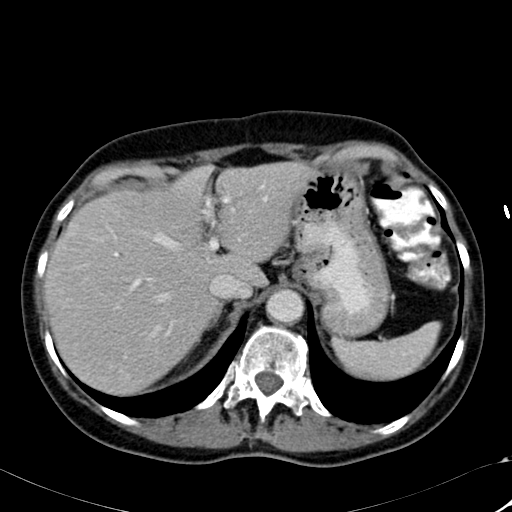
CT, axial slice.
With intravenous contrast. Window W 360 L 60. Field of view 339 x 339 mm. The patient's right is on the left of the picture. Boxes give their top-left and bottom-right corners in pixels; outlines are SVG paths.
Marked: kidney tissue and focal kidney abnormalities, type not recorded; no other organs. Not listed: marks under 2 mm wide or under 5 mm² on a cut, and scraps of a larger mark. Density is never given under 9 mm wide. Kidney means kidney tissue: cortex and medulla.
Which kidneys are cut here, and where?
No kidney is on this slice, which lies less than 3 cm above the level of the kidney.
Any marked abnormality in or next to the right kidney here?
No.
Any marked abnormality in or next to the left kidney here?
No.